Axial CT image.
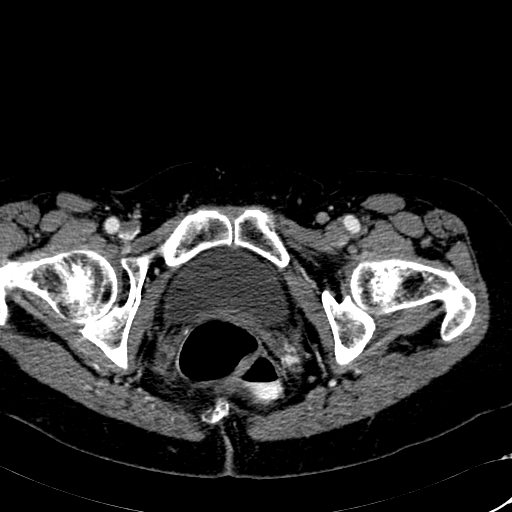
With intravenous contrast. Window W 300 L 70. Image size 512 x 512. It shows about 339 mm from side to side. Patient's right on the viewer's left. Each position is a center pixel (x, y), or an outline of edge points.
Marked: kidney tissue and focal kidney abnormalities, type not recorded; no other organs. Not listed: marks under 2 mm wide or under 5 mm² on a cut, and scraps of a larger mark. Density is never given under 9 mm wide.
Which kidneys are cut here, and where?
No kidney is on this slice, which lies about 18 cm below the level of the kidney.
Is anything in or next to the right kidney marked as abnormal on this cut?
No.
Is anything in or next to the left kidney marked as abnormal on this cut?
No.